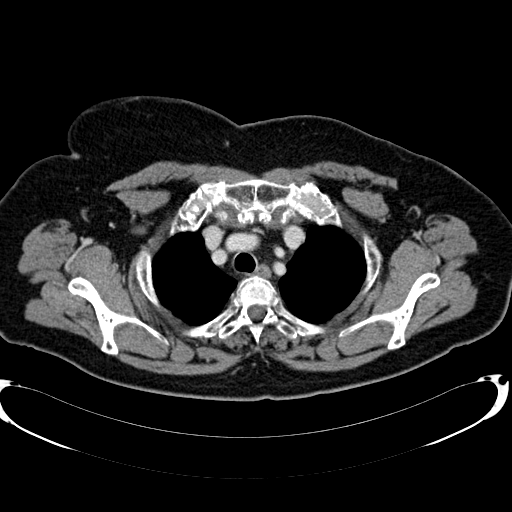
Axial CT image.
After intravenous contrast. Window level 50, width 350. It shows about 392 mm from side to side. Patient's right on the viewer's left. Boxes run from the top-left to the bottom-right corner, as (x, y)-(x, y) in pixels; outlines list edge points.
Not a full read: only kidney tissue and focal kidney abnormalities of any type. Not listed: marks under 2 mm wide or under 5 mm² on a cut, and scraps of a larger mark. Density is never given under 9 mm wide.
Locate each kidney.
The slice lies above the level of the kidneys, by roughly 20 cm; no kidney tissue is cut.
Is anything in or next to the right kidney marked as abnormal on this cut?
No.
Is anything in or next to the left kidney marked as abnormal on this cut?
No.